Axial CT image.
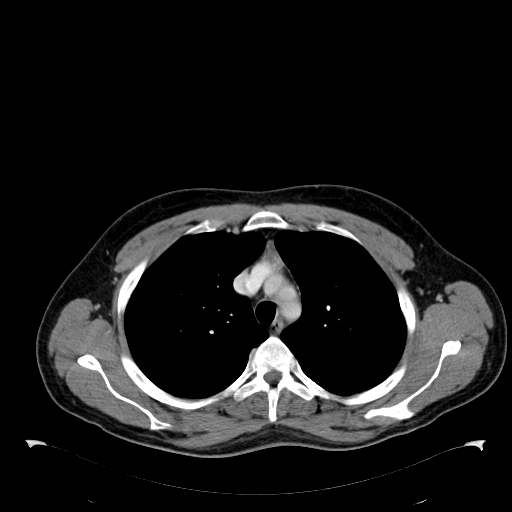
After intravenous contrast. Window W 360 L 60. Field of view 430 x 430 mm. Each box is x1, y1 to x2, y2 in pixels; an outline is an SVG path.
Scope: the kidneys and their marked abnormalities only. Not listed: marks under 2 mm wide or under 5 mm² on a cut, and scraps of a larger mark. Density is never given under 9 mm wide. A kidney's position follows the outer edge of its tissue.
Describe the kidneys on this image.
No kidney is on this slice, which lies roughly 21 cm above the level of the kidneys.